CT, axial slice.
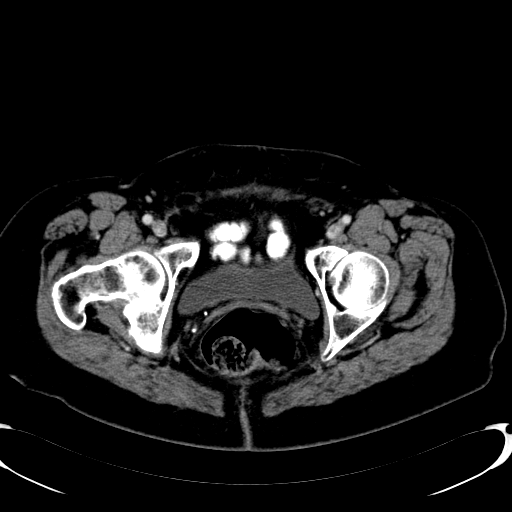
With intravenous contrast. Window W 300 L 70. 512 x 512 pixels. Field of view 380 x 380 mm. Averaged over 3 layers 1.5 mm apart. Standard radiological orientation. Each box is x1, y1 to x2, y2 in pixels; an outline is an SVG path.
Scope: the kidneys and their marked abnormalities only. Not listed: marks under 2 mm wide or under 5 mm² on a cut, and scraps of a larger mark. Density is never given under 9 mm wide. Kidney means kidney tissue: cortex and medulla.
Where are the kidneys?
This slice is roughly 16 cm below the level of the kidneys and shows no kidney.
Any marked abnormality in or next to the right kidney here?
No.
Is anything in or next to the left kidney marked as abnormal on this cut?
No.